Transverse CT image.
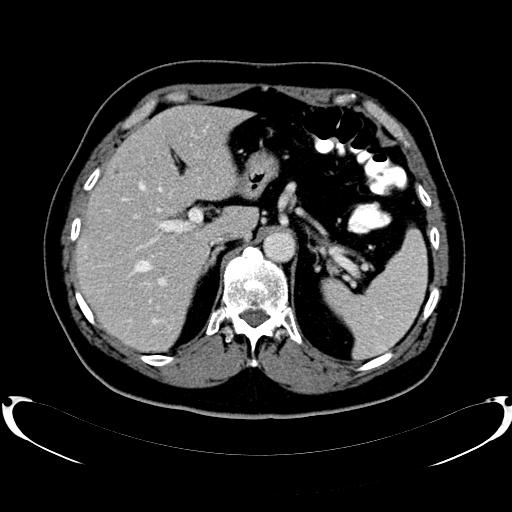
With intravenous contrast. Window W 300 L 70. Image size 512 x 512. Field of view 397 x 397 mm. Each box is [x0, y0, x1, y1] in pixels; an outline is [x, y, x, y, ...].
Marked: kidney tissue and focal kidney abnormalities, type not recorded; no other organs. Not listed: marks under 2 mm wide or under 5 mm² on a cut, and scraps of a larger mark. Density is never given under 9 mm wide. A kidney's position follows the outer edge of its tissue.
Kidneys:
This slice is less than 3 cm above the level of the kidneys and shows no kidney.